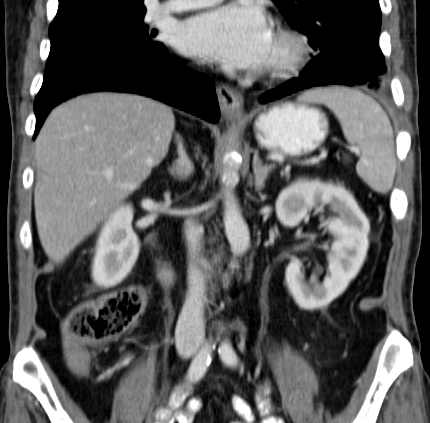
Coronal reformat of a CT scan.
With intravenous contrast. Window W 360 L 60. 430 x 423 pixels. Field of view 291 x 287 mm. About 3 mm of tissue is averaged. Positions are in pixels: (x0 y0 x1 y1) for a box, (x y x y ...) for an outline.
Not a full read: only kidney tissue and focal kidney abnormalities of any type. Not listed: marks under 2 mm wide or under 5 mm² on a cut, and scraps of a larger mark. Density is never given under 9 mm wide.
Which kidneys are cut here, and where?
Right kidney tissue: (90 203 141 292). Left kidney (275 180 371 314).
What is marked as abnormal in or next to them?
No abnormality is recorded in either kidney on this cut.